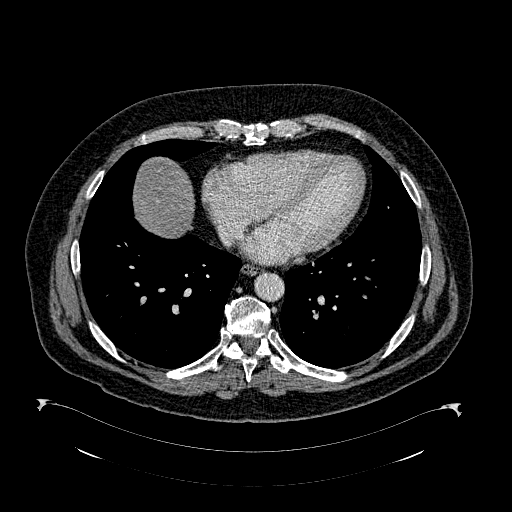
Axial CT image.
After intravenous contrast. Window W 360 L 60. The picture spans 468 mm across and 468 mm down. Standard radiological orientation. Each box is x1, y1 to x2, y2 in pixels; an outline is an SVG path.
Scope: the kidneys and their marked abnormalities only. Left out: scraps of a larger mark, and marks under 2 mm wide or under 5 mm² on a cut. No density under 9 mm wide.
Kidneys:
No kidney is on this slice, which lies roughly 9 cm above the level of the kidneys.